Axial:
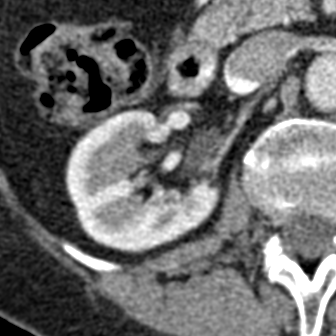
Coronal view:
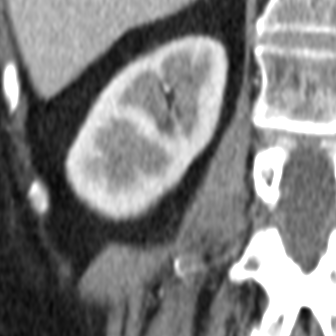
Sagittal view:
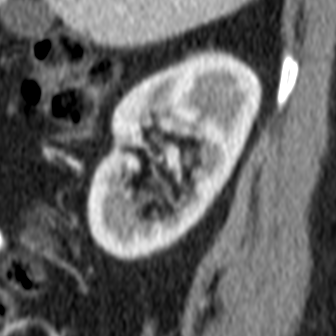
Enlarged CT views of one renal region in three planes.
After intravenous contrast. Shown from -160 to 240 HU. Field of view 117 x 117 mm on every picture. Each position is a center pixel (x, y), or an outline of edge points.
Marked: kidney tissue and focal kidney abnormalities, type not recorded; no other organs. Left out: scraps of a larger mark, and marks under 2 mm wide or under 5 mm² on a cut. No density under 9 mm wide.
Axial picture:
Right kidney tissue: outline (133, 110) (150, 111) (151, 113) (149, 114) (155, 118) (152, 135) (136, 146) (135, 163) (128, 178) (130, 187) (136, 191) (139, 198) (143, 201) (155, 201) (160, 205) (166, 205) (169, 208) (172, 208) (178, 201) (185, 198) (196, 189) (210, 186) (214, 189) (214, 205) (202, 220) (199, 220) (186, 231) (182, 231) (176, 236) (148, 250) (132, 250) (121, 246) (110, 246) (102, 243) (99, 239) (89, 236) (92, 232) (89, 228) (84, 225) (77, 210) (74, 196) (69, 187) (69, 167) (71, 159) (73, 161) (74, 160) (79, 148) (88, 137) (109, 120) (122, 115) (125, 111), cut through its middle third.
The right kidney shows no marked abnormality here.
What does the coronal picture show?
Right kidney tissue: outline (190, 32) (202, 32) (206, 36) (212, 36) (220, 41) (223, 45) (228, 61) (228, 69) (219, 108) (208, 142) (194, 159) (180, 181) (152, 200) (144, 208) (132, 215) (118, 215) (106, 212) (75, 192) (66, 170) (66, 165) (70, 159) (69, 154) (71, 149) (89, 114) (124, 67) (144, 54) (150, 53) (159, 46) (166, 45) (179, 36) (186, 36).
No focal abnormality is marked in the right kidney on this image.
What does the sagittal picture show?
Right kidney tissue: outline (204, 51) (218, 51) (237, 58) (259, 79) (260, 104) (254, 123) (234, 169) (220, 191) (207, 204) (205, 215) (197, 218) (196, 224) (192, 225) (184, 233) (179, 235) (174, 241) (159, 247) (151, 254) (138, 259) (120, 258) (111, 254) (95, 239) (89, 226) (87, 201) (92, 180) (98, 172) (103, 160) (119, 148) (123, 176) (140, 214) (148, 221) (161, 221) (166, 217) (171, 216) (182, 205) (191, 200) (198, 173) (198, 158) (202, 136) (200, 124) (196, 121) (197, 115) (191, 110) (176, 110) (154, 115) (135, 135) (119, 144) (114, 117) (127, 98) (129, 92) (139, 87) (159, 71) (168, 70) (181, 62) (187, 62).
The right kidney shows no marked abnormality here.